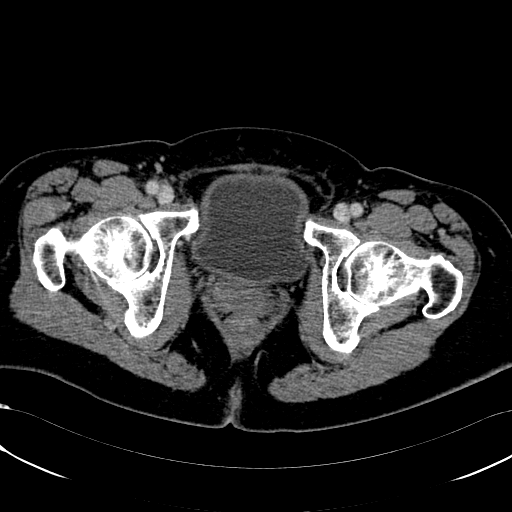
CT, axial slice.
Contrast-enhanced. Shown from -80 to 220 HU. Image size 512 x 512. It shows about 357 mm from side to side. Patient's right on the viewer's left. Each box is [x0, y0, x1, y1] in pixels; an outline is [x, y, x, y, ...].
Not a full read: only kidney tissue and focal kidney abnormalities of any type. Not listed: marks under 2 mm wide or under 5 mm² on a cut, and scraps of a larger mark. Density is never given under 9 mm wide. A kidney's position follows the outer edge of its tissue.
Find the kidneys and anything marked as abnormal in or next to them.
This slice is roughly 14 cm below the level of the kidneys and shows no kidney.